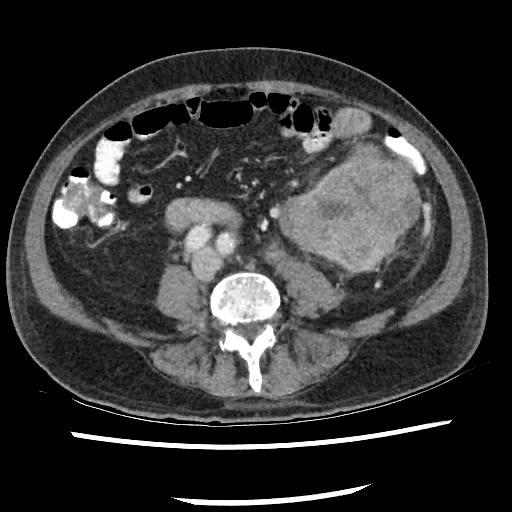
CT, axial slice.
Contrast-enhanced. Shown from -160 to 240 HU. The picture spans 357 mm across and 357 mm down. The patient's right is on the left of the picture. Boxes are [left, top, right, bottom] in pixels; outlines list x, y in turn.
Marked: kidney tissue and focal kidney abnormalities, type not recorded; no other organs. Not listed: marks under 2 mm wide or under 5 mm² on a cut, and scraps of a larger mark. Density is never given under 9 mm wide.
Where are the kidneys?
The right kidney is not seen on this cut. No left kidney tissue is outlined on this cut, only the abnormality.
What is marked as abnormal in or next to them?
- The left kidney has an abnormality of 98 mm, outline [363, 143, 370, 144, 383, 157, 401, 161, 409, 167, 411, 171, 411, 180, 419, 196, 419, 212, 412, 226, 395, 243, 394, 249, 391, 253, 385, 255, 374, 269, 370, 271, 355, 272, 338, 265, 330, 259, 310, 252, 294, 244, 288, 238, 282, 228, 280, 221, 280, 209, 287, 202, 295, 198, 304, 196, 311, 192, 328, 174, 340, 166, 352, 154, 354, 150]; about 70 HU inside.